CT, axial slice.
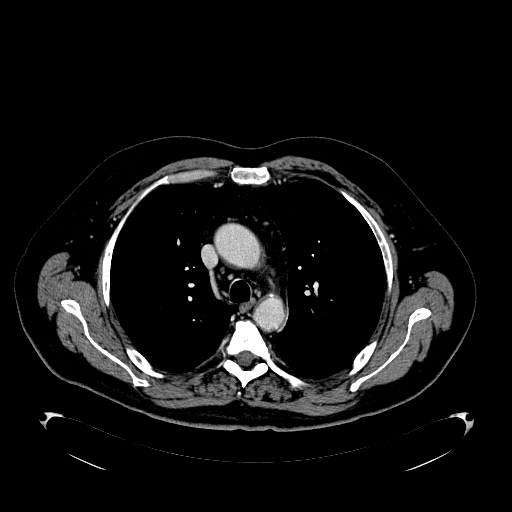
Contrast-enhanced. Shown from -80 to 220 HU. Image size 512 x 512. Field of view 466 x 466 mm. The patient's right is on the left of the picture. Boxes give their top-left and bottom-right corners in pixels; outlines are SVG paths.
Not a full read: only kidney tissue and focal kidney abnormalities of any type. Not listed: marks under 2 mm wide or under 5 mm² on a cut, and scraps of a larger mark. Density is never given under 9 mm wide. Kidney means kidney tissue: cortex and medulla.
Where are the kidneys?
No kidney is on this slice, which lies about 22 cm above the level of the kidneys.
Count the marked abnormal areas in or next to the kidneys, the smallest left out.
None.